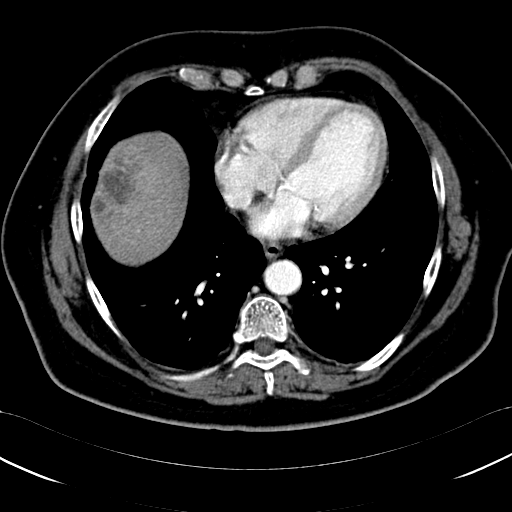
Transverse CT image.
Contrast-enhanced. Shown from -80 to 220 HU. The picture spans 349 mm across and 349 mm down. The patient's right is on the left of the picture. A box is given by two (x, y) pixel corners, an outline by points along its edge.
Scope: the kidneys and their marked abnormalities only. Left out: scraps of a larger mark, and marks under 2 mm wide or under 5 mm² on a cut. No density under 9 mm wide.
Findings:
This slice is roughly 6 cm above the level of the kidneys and shows no kidney.